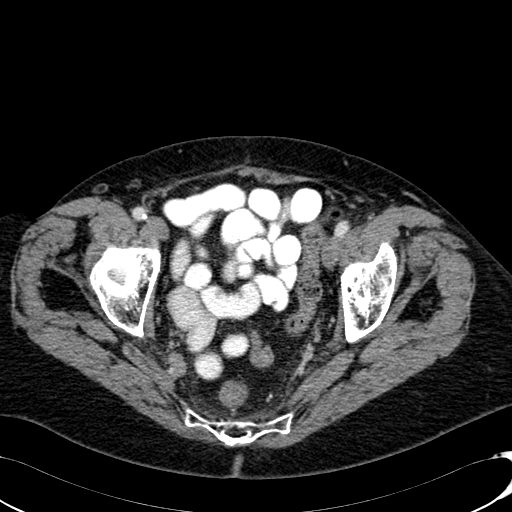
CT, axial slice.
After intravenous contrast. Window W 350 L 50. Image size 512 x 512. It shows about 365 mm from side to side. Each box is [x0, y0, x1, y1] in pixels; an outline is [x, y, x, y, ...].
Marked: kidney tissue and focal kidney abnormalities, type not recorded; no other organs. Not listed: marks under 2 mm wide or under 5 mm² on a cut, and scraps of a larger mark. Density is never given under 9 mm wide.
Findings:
This slice is roughly 11 cm below the level of the kidneys and shows no kidney.